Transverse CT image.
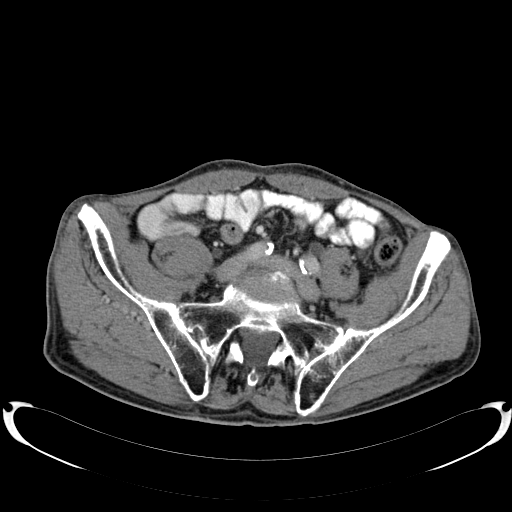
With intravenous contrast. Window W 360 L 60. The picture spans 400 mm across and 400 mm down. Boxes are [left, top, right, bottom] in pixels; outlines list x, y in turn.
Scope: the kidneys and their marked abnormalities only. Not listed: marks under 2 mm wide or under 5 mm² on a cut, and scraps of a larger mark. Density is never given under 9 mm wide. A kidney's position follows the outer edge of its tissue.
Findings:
No kidney is on this slice, which lies roughly 6 cm below the level of the kidneys.